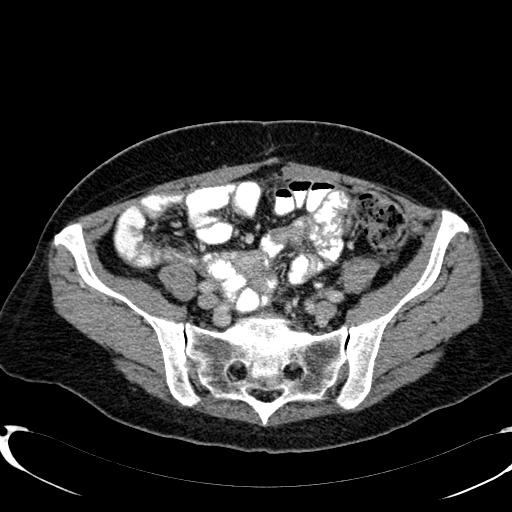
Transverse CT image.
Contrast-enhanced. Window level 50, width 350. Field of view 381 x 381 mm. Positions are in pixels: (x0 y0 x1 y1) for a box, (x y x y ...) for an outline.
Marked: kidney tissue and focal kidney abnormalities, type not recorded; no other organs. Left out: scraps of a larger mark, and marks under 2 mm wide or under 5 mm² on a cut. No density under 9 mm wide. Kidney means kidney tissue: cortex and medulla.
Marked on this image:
The slice lies below the level of the kidneys, by about 7 cm; no kidney tissue is cut.